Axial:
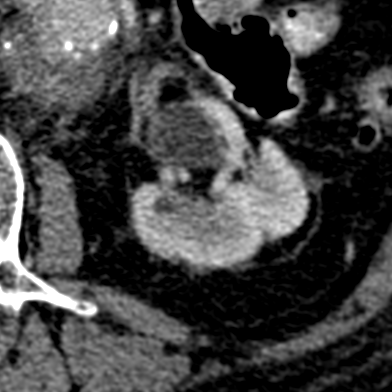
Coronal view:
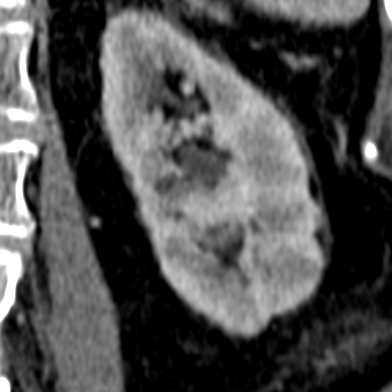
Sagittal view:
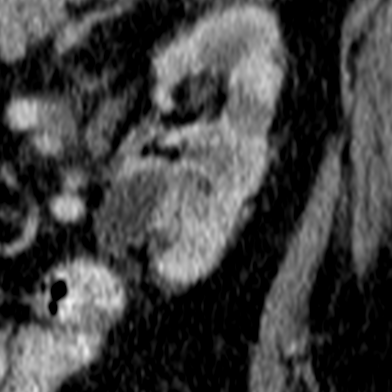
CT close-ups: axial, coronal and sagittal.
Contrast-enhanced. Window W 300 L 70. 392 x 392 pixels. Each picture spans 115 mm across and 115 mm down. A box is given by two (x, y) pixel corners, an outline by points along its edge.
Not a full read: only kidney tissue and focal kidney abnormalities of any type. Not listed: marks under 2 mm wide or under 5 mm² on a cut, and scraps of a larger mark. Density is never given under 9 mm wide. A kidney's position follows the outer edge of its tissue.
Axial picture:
Left kidney (128, 134)-(314, 274); the slice crosses its middle third.
Lesion of the left kidney, medial part, 7 x 6 mm, at (149, 191)-(175, 217). Left renal lesion, at (169, 251)-(189, 266); under 5 mm on this cut. 6 x 5 mm lesion of the left kidney, lateral part, at (303, 172)-(323, 195).
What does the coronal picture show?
Left kidney (98, 3)-(328, 342).
7 x 5 mm lesion of the left kidney, medial middle third, at (150, 179)-(179, 198). Lesion of the left kidney, medial middle third, 7 x 4 mm, at (162, 209)-(189, 225).
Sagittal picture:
Left kidney (151, 2)-(289, 291).
7 x 4 mm lesion of the left kidney, anterior part, at (145, 240)-(174, 259). The left kidney has a lesion of 6 x 4 mm, middle third, at (192, 179)-(216, 198).
The lesion at (149, 191)-(175, 217) (axial), (150, 179)-(179, 198) (coronal) and (192, 179)-(216, 198) (sagittal) is one and the same: left kidney, medial middle third, 7 mm wide, 6 mm deep and 4 mm tall on these cuts.